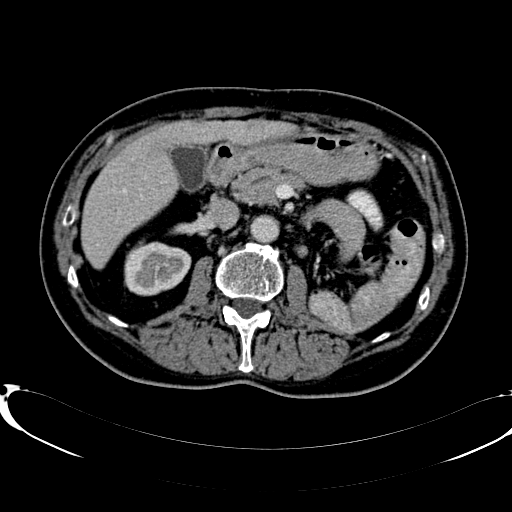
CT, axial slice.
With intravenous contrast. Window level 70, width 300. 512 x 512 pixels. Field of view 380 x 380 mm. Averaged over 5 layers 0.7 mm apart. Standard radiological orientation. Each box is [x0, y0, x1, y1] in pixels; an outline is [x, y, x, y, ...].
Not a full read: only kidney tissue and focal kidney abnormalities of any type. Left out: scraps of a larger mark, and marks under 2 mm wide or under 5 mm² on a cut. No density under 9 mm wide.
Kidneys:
The right renal parenchyma is at [123, 241, 193, 298], cut through its upper pole. The left kidney is not seen on this cut.
The right kidney shows no marked focal lesion here.